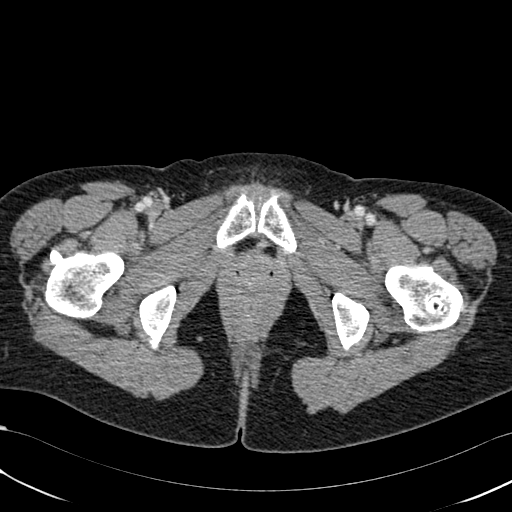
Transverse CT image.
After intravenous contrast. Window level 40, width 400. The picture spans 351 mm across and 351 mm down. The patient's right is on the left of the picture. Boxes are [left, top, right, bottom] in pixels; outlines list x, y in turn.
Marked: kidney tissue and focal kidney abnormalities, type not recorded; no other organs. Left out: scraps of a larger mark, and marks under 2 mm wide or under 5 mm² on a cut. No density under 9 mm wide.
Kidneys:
This slice is about 21 cm below the level of the kidneys and shows no kidney.